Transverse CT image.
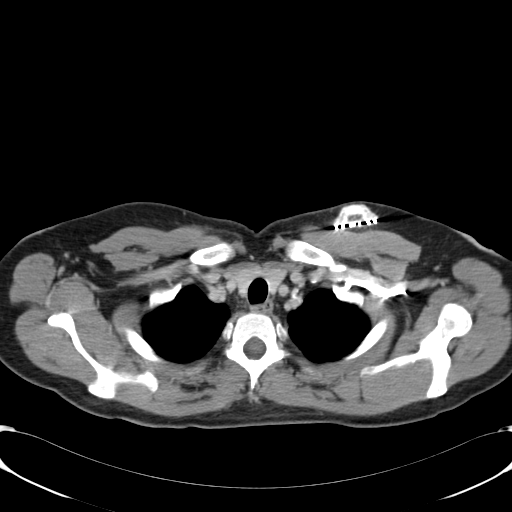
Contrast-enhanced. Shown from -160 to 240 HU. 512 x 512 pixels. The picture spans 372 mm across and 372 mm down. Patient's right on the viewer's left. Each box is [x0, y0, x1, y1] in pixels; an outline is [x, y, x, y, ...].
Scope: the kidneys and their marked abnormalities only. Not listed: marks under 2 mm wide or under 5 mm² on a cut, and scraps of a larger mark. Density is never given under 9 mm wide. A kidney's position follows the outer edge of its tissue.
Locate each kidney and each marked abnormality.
This slice is roughly 20 cm above the level of the kidneys and shows no kidney.